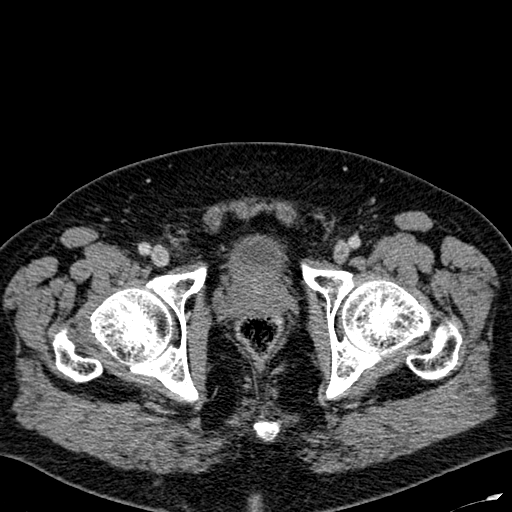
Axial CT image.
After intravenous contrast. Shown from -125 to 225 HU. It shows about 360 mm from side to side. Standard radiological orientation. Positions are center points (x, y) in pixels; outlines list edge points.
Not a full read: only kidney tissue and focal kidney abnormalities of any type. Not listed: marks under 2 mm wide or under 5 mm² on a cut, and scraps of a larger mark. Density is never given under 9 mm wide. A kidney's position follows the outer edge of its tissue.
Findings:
The slice lies below the level of the kidneys, by roughly 19 cm; no kidney tissue is cut.